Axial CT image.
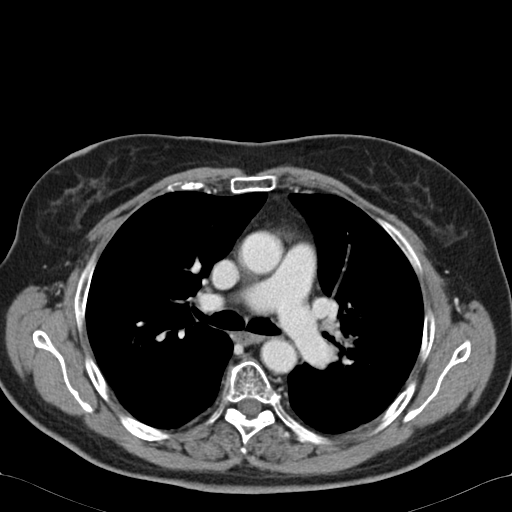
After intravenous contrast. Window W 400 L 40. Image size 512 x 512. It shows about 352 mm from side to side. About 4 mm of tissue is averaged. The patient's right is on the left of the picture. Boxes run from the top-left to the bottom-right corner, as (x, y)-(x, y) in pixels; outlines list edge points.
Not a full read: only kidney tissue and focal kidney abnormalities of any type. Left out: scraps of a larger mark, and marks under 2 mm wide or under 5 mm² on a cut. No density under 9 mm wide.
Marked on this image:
No kidney is on this slice, which lies about 16 cm above the level of the kidney.